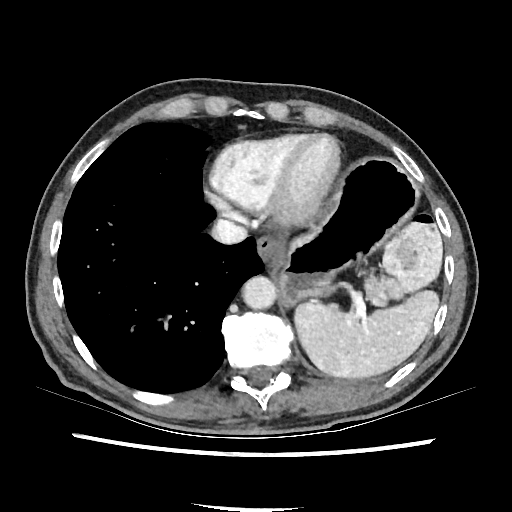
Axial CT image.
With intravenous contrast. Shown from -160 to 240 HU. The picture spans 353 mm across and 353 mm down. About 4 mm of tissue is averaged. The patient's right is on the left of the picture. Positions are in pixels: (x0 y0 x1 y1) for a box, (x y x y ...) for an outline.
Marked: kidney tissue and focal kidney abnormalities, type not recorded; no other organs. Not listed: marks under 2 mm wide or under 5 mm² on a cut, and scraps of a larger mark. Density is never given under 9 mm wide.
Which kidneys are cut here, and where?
No kidney is on this slice, which lies less than 3 cm above the level of the kidneys.
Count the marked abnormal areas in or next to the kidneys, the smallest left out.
None.